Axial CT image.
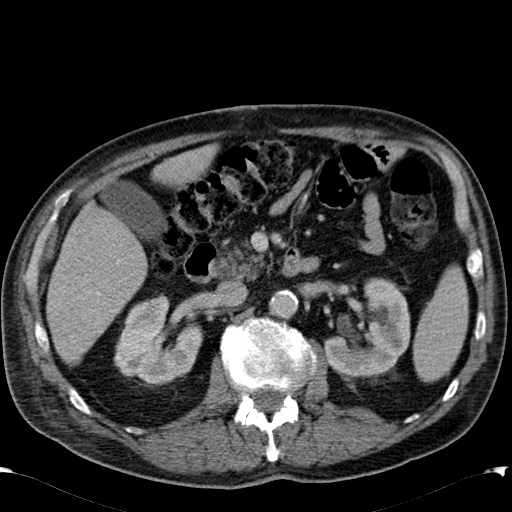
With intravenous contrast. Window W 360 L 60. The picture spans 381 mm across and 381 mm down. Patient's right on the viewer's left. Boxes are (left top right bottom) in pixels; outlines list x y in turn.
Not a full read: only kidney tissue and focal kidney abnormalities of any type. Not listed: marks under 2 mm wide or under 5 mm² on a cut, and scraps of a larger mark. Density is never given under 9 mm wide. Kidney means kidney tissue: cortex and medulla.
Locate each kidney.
Right kidney (112 294 204 387); the slice crosses its interpolar region. Left kidney tissue: (322 276 413 379), cut through its interpolar region.
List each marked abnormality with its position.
No focal abnormality is marked in the right kidney on this image.